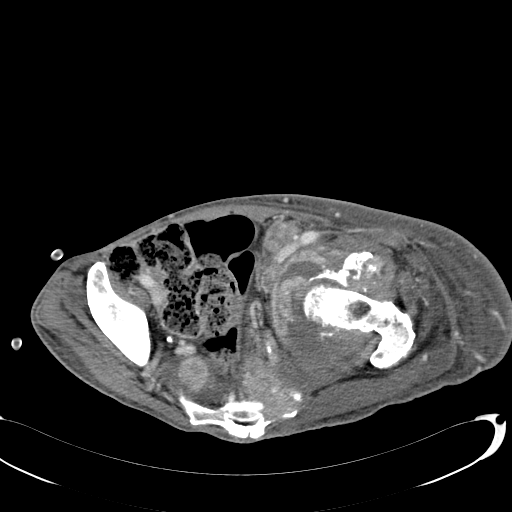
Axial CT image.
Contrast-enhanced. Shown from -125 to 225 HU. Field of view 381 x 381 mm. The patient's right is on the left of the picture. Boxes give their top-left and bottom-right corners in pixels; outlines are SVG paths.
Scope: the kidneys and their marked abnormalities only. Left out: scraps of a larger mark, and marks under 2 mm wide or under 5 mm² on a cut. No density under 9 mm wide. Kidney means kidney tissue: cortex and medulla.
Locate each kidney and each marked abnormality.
The slice lies below the level of the kidney, by roughly 8 cm; no kidney tissue is cut.